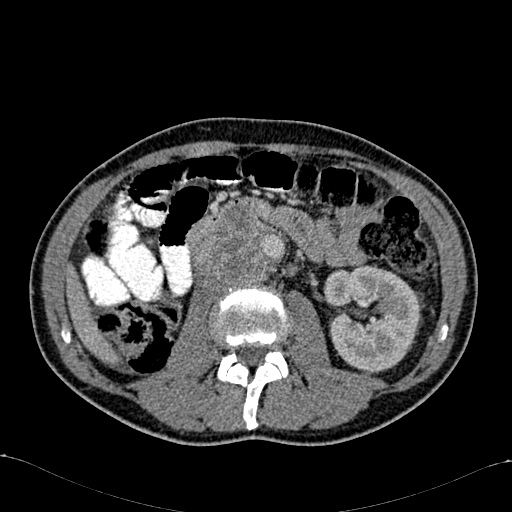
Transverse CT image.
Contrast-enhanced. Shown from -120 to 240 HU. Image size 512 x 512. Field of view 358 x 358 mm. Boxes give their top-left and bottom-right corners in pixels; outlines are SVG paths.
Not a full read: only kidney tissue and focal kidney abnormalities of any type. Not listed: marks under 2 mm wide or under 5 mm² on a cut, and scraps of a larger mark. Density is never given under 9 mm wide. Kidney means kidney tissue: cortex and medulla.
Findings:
There is no right kidney. Left kidney x1=323 y1=264 x2=421 y2=374.
No focal abnormality is marked in the left kidney on this image.